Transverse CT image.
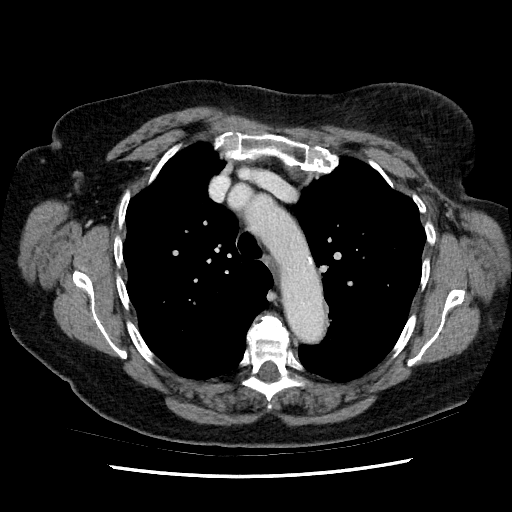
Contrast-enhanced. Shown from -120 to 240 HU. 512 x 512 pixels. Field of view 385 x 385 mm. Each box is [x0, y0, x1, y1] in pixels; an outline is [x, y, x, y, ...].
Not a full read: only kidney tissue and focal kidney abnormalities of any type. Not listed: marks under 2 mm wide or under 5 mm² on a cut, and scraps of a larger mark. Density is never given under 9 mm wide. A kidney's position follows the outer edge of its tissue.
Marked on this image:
No kidney is on this slice, which lies about 13 cm above the level of the kidneys.